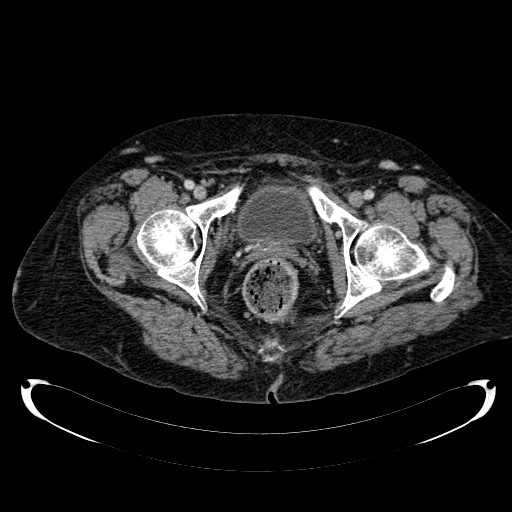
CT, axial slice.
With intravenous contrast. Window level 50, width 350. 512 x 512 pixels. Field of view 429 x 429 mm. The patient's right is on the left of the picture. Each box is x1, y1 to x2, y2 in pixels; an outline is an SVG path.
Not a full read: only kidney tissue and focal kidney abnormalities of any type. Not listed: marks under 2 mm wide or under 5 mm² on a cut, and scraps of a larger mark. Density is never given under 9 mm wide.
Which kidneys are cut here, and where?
The slice lies below the level of the kidney, by about 17 cm; no kidney tissue is cut.
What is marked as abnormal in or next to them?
None.